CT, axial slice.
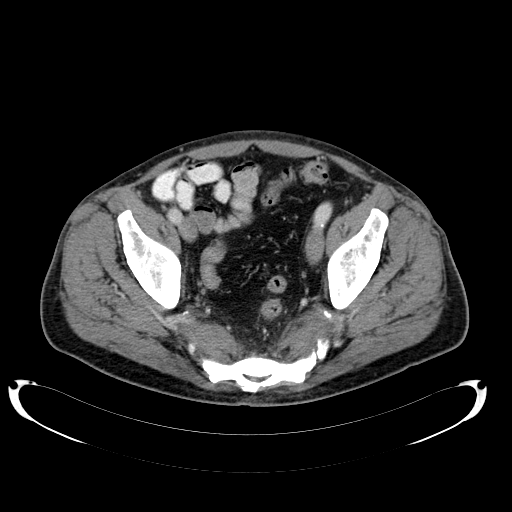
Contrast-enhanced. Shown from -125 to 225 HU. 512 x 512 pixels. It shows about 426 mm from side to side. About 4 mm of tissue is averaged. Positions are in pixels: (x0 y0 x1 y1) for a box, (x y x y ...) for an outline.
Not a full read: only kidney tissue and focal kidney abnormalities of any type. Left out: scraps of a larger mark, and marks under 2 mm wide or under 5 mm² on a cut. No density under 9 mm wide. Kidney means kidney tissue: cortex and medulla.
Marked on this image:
No kidney is on this slice, which lies roughly 11 cm below the level of the kidneys.